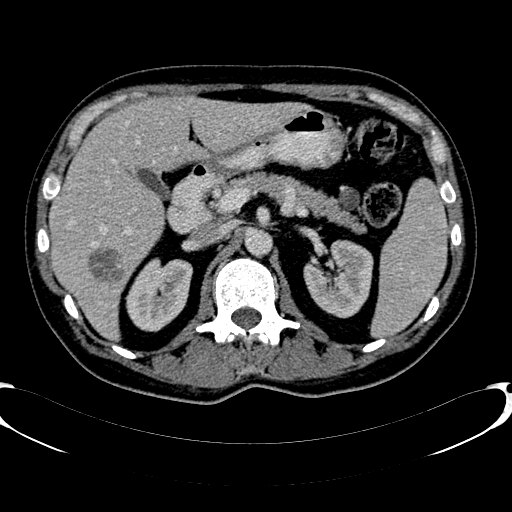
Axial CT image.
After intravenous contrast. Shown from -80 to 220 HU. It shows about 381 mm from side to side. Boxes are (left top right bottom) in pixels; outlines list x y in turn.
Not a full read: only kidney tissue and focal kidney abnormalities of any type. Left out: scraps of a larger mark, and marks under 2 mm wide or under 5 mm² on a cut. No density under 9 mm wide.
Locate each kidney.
Right kidney tissue: (126 257 195 334), cut through its upper pole. Left kidney tissue: (302 238 376 320), at the level of its mid portion.
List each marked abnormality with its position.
No focal abnormality is marked in either kidney on this image.